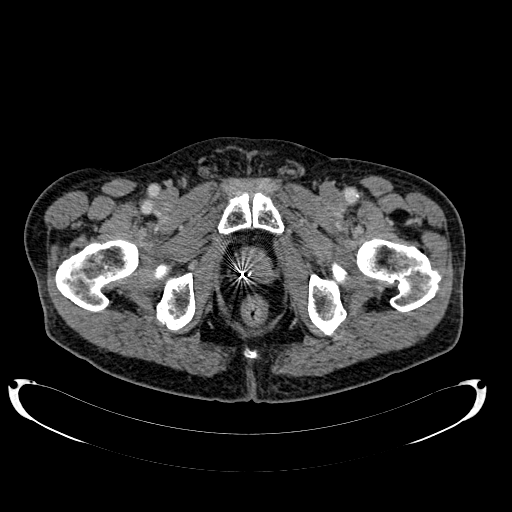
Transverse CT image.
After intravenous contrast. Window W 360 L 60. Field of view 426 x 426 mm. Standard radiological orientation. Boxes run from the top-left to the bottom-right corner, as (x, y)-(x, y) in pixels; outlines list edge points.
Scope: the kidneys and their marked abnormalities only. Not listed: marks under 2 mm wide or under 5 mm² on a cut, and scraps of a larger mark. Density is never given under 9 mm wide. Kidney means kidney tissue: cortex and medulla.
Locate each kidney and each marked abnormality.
The slice lies below the level of the kidneys, by roughly 19 cm; no kidney tissue is cut.